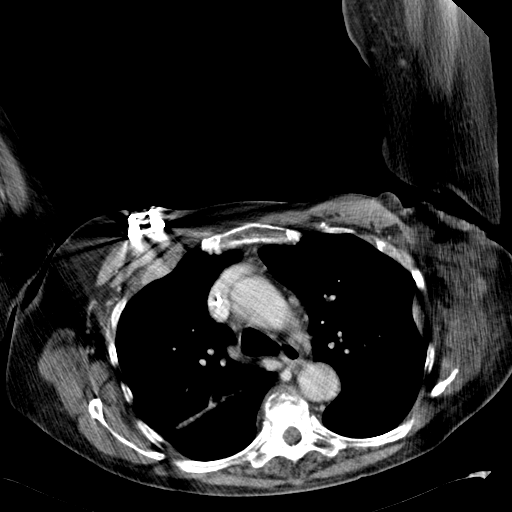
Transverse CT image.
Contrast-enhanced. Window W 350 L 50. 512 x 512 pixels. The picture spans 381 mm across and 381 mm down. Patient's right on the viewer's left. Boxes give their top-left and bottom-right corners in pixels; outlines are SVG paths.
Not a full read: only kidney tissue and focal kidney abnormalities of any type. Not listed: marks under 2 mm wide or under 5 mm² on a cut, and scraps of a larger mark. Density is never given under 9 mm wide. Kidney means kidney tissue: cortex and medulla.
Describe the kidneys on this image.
No kidney is on this slice, which lies roughly 14 cm above the level of the kidneys.